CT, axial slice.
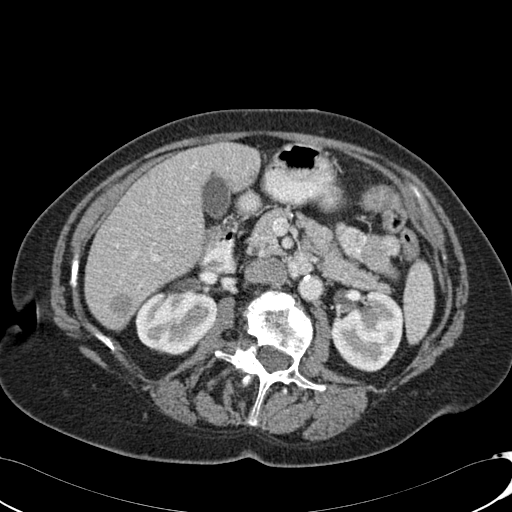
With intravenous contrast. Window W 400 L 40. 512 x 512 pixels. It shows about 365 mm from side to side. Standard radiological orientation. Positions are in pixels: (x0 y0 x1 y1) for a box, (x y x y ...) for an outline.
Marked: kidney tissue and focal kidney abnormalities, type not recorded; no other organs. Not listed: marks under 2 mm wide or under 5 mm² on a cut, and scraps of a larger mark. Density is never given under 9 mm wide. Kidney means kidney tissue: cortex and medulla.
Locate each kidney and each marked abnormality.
Right kidney (134 291 219 357), at the level of its interpolar region. Left kidney tissue: (330 290 405 374); the slice crosses its interpolar region.
No lesion is recorded in either kidney on this cut.